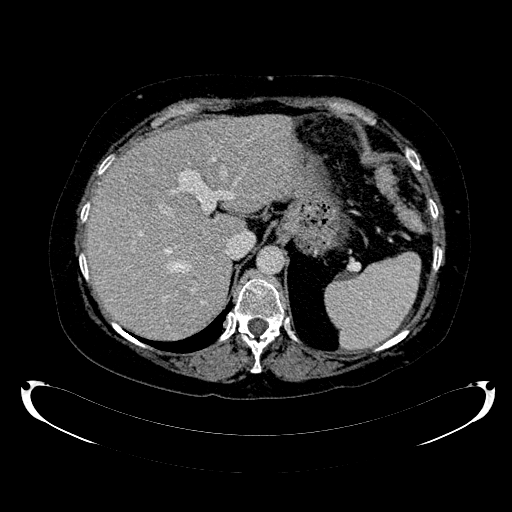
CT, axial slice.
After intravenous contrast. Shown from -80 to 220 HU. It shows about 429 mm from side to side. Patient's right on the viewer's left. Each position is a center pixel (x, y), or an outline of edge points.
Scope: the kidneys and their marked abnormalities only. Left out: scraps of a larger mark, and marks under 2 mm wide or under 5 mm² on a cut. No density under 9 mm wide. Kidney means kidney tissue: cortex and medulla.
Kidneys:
No kidney is on this slice, which lies less than 3 cm above the level of the kidney.